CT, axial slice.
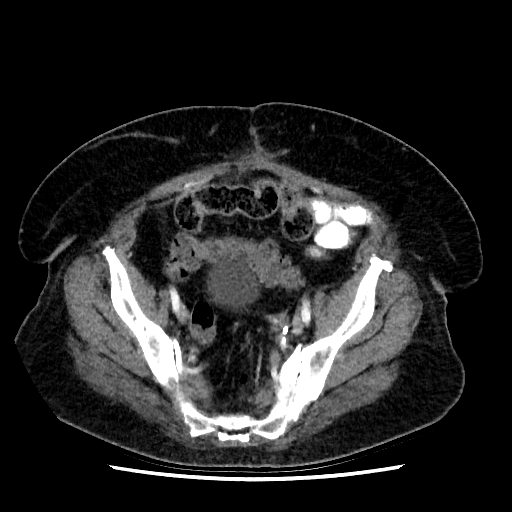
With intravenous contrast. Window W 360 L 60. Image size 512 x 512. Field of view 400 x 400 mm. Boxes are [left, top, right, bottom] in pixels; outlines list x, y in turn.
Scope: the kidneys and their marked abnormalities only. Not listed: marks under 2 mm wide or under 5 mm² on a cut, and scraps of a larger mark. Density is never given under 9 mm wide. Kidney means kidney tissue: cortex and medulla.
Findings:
No kidney is on this slice, which lies about 8 cm below the level of the kidneys.